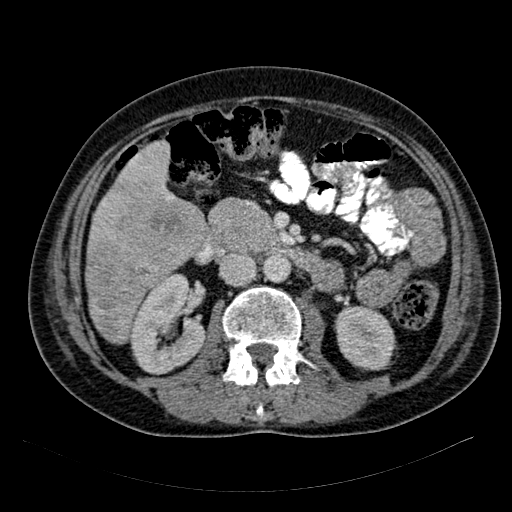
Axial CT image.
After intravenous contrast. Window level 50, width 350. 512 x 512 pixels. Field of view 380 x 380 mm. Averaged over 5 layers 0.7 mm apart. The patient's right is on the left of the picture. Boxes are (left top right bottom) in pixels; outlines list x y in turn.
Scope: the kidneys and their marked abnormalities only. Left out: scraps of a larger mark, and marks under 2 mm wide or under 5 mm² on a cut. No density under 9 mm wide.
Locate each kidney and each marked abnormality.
Right kidney tissue: outline (172 277 182 277 185 279 188 282 188 292 187 296 185 297 185 302 183 300 174 316 173 320 163 325 159 331 158 348 160 350 169 348 182 337 184 325 187 325 191 322 196 322 203 328 205 331 205 340 199 350 186 362 164 374 154 375 149 372 145 372 146 370 140 366 136 361 132 345 132 332 138 318 138 313 140 312 147 297 160 284). Left kidney tissue: outline (351 308 372 309 369 310 381 314 392 328 396 338 394 344 394 353 390 363 386 368 356 368 342 353 337 338 338 316 342 311), cut through its lower pole.
No focal abnormality is recorded in either kidney on this cut.